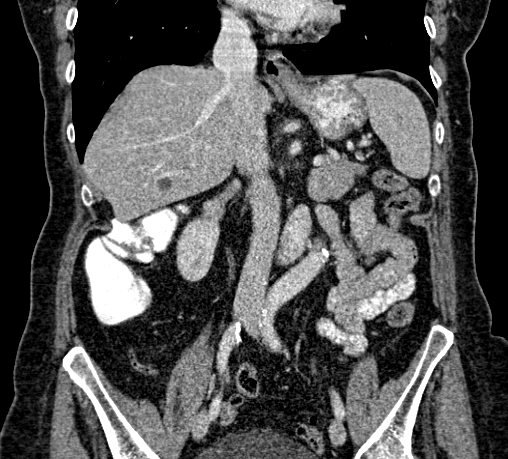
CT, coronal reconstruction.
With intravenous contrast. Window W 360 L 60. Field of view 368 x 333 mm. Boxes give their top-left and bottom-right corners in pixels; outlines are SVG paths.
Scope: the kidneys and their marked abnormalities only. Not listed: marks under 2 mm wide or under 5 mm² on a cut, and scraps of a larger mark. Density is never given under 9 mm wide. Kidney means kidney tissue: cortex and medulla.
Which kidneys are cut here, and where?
Right kidney x1=175 y1=215 x2=221 y2=284. The left kidney is not seen on this cut.
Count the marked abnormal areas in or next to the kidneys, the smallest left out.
None.
No focal abnormality is marked in the right kidney on this image.